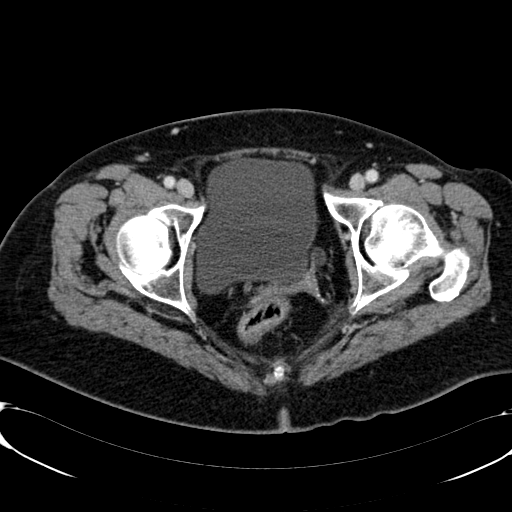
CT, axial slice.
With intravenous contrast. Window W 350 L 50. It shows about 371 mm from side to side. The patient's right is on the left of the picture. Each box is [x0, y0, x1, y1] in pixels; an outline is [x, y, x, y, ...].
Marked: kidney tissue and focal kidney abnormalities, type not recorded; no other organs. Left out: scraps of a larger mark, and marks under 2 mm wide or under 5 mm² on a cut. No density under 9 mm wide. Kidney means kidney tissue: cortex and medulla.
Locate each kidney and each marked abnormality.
This slice is roughly 16 cm below the level of the kidneys and shows no kidney.